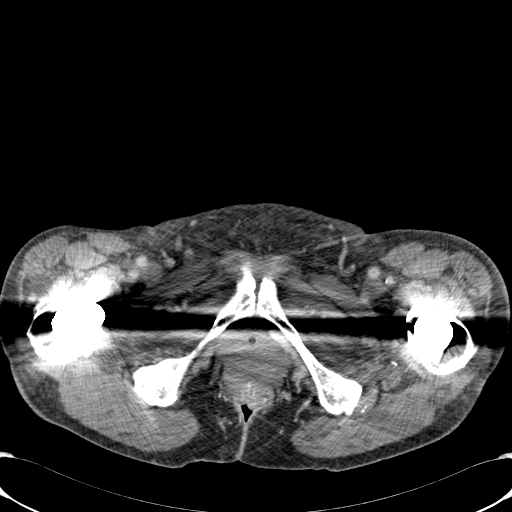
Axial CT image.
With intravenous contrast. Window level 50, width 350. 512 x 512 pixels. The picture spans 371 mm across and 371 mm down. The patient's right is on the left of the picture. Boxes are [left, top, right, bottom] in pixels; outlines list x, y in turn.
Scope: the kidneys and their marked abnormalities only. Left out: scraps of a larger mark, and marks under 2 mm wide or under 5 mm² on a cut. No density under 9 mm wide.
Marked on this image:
No kidney is on this slice, which lies roughly 19 cm below the level of the kidneys.